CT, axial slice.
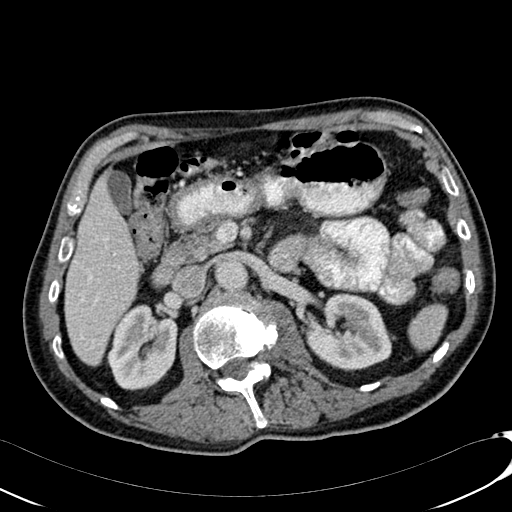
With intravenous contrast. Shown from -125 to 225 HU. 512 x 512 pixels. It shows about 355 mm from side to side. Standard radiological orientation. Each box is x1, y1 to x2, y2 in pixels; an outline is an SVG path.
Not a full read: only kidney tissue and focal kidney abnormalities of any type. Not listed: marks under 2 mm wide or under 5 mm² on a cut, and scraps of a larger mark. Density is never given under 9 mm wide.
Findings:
Right kidney tissue: x1=109 y1=305 x2=179 y2=391. Left kidney tissue: x1=307 y1=293 x2=393 y2=371, at the level of its mid portion.
No focal lesion is recorded in either kidney on this cut.